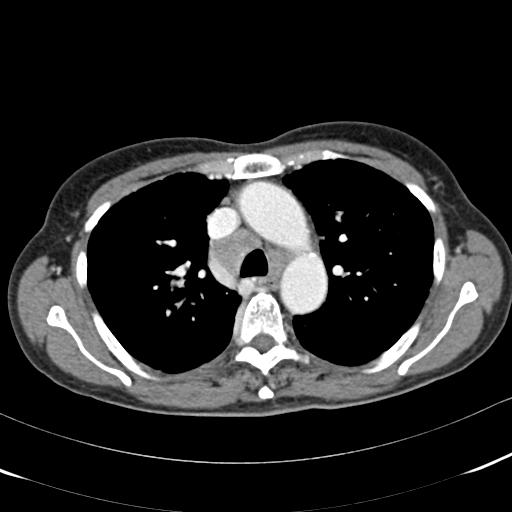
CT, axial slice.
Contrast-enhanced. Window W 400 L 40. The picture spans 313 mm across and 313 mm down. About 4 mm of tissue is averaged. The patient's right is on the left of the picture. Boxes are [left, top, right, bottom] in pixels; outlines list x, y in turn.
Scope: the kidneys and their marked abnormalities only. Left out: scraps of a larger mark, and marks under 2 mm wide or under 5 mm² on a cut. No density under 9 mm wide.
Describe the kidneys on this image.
This slice is roughly 15 cm above the level of the kidneys and shows no kidney.